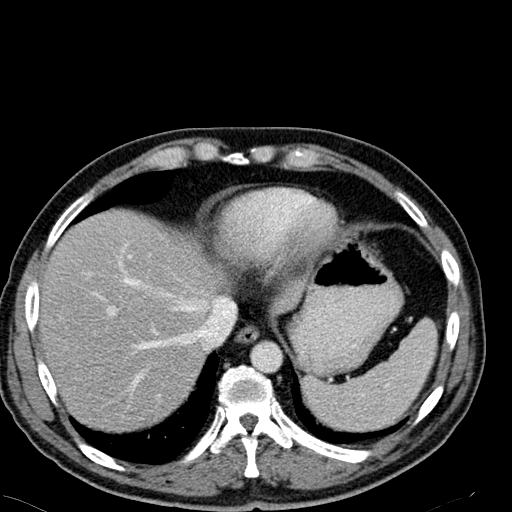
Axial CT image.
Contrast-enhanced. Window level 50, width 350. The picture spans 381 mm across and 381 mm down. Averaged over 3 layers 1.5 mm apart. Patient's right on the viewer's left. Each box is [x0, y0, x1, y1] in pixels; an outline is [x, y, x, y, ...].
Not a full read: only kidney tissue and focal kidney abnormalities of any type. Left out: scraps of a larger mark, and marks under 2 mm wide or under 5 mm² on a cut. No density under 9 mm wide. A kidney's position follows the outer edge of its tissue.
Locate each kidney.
The slice lies above the level of the kidneys, by roughly 6 cm; no kidney tissue is cut.
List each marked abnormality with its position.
None.